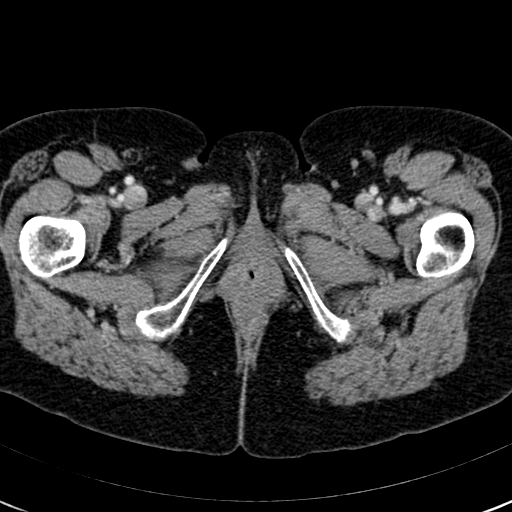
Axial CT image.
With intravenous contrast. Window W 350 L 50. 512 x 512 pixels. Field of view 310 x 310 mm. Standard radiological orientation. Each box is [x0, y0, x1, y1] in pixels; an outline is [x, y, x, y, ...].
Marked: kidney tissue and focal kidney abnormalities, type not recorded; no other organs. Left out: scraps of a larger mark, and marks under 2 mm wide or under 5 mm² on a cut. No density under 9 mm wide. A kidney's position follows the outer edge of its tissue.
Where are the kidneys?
No kidney is on this slice, which lies roughly 25 cm below the level of the kidneys.
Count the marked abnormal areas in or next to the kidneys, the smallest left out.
None.